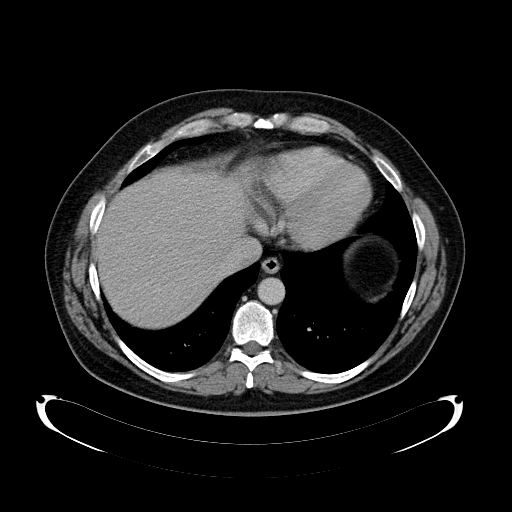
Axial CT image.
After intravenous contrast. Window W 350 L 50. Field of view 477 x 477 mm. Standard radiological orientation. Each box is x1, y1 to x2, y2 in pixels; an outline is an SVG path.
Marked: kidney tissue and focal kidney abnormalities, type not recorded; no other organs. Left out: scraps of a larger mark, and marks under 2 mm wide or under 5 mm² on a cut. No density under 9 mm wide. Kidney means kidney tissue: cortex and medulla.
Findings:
The slice lies above the level of the kidneys, by roughly 7 cm; no kidney tissue is cut.